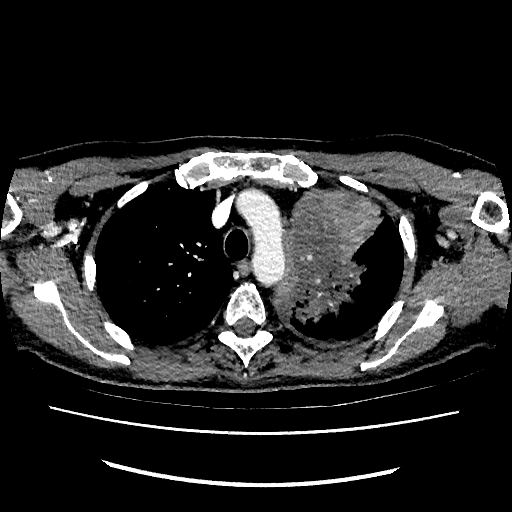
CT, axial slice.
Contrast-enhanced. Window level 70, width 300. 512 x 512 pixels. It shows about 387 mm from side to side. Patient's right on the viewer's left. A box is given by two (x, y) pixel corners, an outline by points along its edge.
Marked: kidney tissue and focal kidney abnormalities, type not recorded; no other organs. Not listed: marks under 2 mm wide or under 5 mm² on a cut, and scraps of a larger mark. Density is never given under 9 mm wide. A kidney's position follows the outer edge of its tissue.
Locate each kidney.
No kidney is on this slice, which lies about 22 cm above the level of the kidney.
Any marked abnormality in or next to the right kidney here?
No.
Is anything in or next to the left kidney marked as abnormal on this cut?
No.